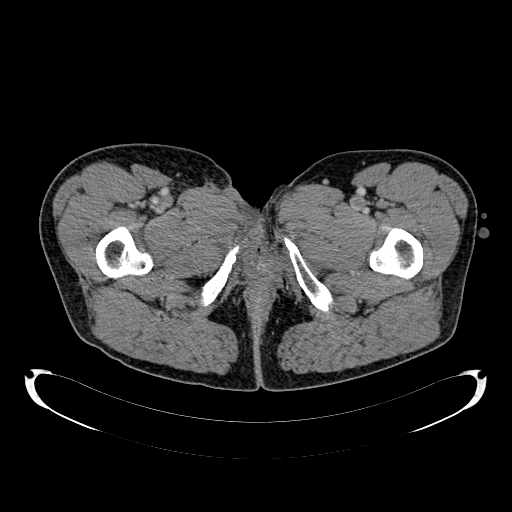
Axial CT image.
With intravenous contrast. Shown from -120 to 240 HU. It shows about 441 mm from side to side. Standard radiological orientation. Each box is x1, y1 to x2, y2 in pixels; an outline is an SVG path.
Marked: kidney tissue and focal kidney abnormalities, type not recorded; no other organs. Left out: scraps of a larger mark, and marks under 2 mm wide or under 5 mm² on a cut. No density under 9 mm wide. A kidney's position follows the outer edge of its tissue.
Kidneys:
This slice is roughly 22 cm below the level of the kidneys and shows no kidney.